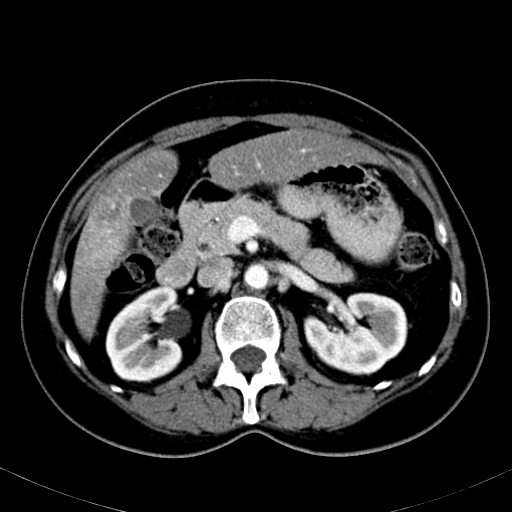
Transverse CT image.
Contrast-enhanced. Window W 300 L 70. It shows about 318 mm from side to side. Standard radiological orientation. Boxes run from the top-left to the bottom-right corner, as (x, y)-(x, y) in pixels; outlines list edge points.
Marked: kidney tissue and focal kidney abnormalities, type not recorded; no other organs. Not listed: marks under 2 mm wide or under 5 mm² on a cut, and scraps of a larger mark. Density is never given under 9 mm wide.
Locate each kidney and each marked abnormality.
Right kidney tissue: outline (158, 287) (169, 287) (177, 294) (177, 299) (175, 303) (168, 309) (168, 311) (165, 308) (165, 311) (156, 313) (152, 317) (148, 318) (146, 321) (143, 322) (143, 337) (153, 348) (155, 348) (159, 342) (165, 340) (172, 340) (176, 342) (182, 350) (182, 360) (173, 370) (159, 378) (150, 381) (126, 381) (120, 378) (115, 373) (108, 353) (106, 351) (106, 338) (108, 335) (110, 324) (113, 319) (128, 304) (144, 293); the slice crosses its middle third. Left kidney tissue: outline (358, 293) (379, 294) (376, 295) (387, 297) (394, 300) (403, 309) (407, 320) (406, 339) (401, 351) (397, 355) (388, 360) (376, 371) (363, 374) (357, 374) (339, 369) (324, 361) (310, 346) (305, 333) (305, 321) (308, 318) (319, 319) (331, 333) (338, 335) (347, 335) (354, 329) (370, 330) (372, 328) (369, 325) (368, 319) (365, 316) (356, 317) (352, 313) (347, 301) (350, 296); the slice crosses its middle third.
No focal lesion is recorded in either kidney on this cut.